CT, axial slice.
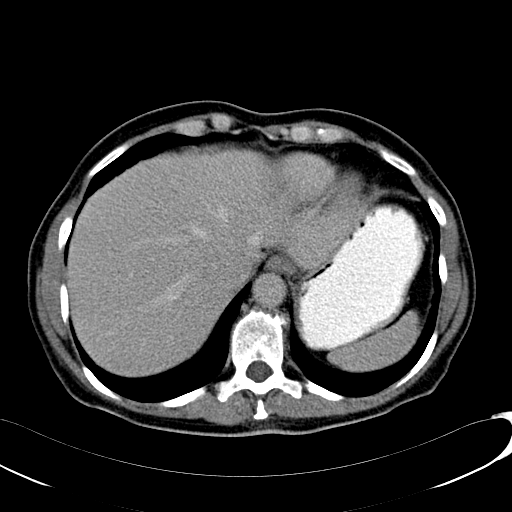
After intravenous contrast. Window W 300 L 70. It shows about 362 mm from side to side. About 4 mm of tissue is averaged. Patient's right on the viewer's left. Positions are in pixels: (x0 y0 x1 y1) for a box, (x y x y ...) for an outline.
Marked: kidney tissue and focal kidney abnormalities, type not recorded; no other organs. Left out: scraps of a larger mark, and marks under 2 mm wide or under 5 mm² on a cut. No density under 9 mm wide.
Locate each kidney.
The slice lies above the level of the kidneys, by less than 3 cm; no kidney tissue is cut.
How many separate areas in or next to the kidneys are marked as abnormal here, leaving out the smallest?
None.